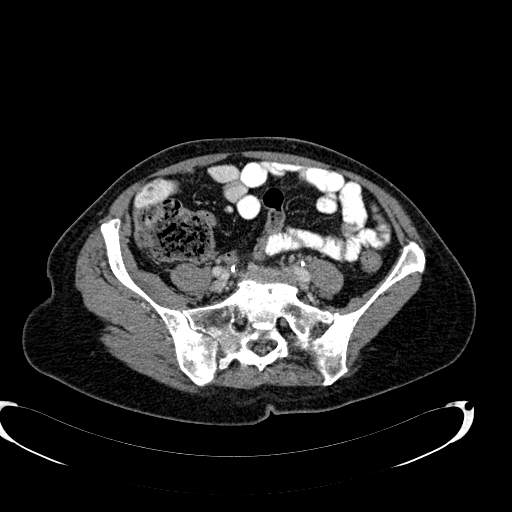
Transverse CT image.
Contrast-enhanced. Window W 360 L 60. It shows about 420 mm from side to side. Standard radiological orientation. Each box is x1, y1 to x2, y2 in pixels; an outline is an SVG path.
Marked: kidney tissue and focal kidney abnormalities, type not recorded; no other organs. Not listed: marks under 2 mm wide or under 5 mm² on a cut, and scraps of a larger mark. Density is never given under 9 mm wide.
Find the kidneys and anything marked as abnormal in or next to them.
The slice lies below the level of the kidneys, by roughly 8 cm; no kidney tissue is cut.